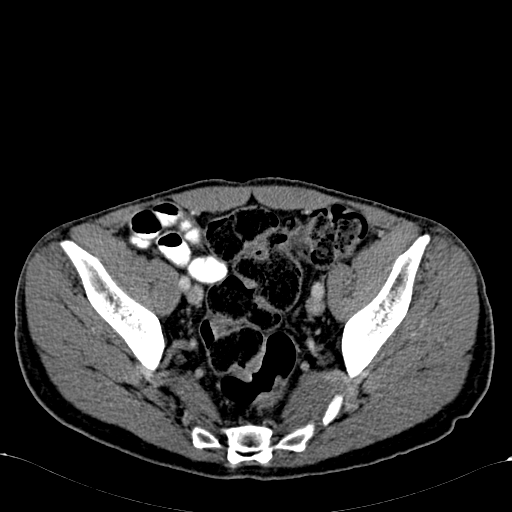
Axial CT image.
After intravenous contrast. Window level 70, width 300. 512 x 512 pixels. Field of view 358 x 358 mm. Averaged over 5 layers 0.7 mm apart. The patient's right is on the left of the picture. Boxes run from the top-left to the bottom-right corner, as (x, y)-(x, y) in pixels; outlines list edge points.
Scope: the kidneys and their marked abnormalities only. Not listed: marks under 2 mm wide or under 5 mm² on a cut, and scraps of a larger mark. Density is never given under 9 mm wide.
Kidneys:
The slice lies below the level of the kidney, by about 11 cm; no kidney tissue is cut.